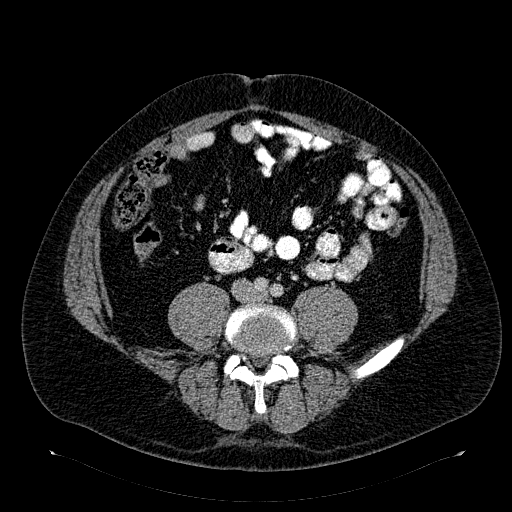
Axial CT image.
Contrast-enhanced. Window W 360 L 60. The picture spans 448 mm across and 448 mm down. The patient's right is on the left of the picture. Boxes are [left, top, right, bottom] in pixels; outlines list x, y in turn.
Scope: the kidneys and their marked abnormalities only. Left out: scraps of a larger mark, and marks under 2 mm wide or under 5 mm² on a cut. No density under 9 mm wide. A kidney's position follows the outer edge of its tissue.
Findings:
The slice lies below the level of the kidneys, by about 5 cm; no kidney tissue is cut.